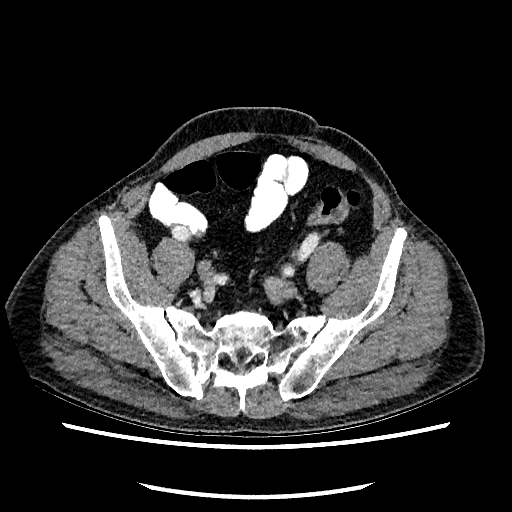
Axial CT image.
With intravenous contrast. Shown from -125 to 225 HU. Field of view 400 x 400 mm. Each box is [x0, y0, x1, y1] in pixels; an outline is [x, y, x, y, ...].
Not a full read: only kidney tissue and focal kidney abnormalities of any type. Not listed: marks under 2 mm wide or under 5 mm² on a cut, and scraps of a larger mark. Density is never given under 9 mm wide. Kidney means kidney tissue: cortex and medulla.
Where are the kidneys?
This slice is about 10 cm below the level of the kidneys and shows no kidney.
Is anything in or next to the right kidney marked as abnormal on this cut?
No.
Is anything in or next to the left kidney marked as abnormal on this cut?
No.